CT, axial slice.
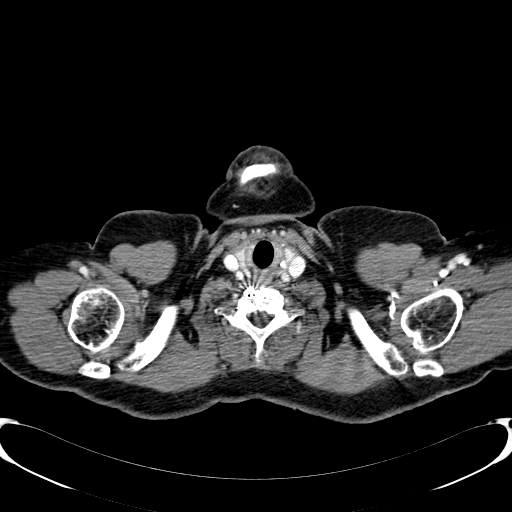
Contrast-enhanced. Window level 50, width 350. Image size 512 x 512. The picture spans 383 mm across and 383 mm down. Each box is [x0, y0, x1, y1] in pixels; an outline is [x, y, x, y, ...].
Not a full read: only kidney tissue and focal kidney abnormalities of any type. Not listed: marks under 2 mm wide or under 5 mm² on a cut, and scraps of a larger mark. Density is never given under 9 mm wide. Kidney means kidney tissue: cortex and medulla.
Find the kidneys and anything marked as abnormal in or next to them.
The slice lies above the level of the kidneys, by about 28 cm; no kidney tissue is cut.